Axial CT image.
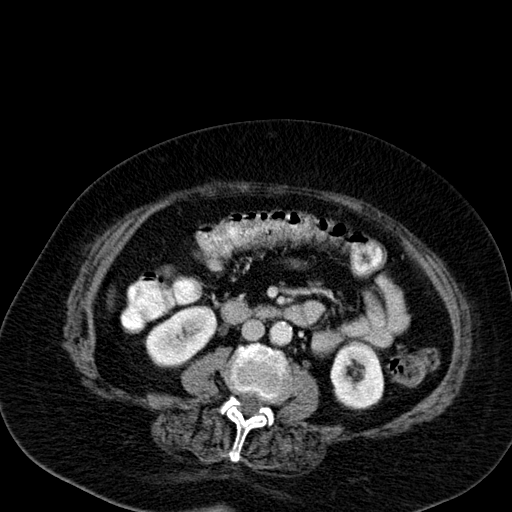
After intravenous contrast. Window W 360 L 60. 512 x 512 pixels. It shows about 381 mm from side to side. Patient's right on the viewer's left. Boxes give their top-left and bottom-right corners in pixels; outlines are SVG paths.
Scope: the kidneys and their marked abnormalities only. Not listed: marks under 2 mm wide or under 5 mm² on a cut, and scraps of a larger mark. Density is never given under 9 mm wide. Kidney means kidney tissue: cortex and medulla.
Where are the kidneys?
Right kidney tissue: x1=144 y1=304 x2=218 y2=368; the slice crosses its lower third. Left kidney x1=329 y1=341 x2=386 y2=411.
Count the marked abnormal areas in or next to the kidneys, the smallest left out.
None.
No focal abnormality is recorded in either kidney on this cut.